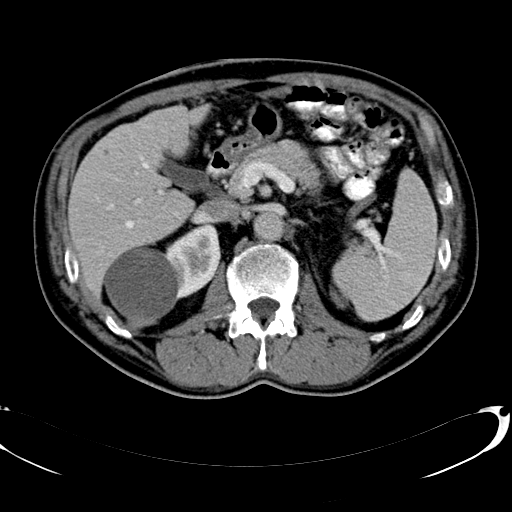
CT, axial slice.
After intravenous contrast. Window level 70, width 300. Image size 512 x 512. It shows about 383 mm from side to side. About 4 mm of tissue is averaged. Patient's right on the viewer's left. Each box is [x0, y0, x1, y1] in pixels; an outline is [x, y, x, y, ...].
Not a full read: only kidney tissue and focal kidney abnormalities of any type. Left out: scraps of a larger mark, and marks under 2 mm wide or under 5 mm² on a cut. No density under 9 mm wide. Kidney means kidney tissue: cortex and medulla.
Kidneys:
Right kidney tissue: outline [202, 226, 213, 226, 217, 231, 219, 250, 221, 251, 221, 259, 219, 260, 219, 265, 213, 277, 205, 286, 203, 286, 201, 289, 195, 290, 193, 293, 181, 297, 179, 301, 174, 303, 177, 295, 177, 289, 179, 287, 179, 282, 177, 278, 178, 274, 170, 265, 165, 255, 168, 252, 168, 249, 178, 239, 183, 237, 190, 231], at the level of its upper third. No left kidney on this image.
57 x 56 mm abnormality of the right kidney, lateral part, outline [141, 245, 146, 246, 149, 249, 165, 254, 170, 264, 178, 273, 177, 277, 179, 281, 179, 288, 177, 290, 177, 296, 173, 305, 165, 314, 153, 319, 131, 319, 120, 313, 112, 304, 107, 294, 106, 287, 102, 283, 107, 269, 119, 256, 125, 251]; about 35 HU inside, lower than the kidney tissue beside it (about 130 HU).